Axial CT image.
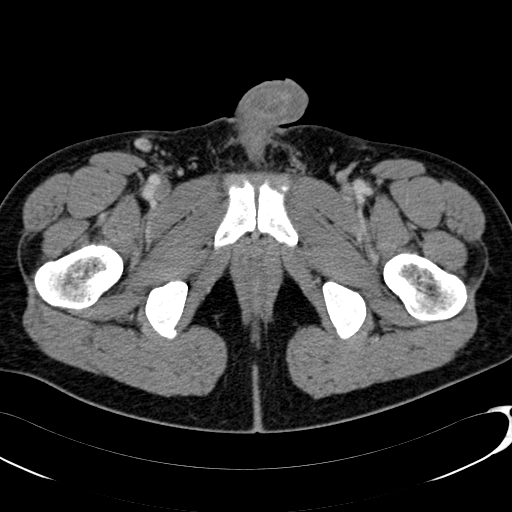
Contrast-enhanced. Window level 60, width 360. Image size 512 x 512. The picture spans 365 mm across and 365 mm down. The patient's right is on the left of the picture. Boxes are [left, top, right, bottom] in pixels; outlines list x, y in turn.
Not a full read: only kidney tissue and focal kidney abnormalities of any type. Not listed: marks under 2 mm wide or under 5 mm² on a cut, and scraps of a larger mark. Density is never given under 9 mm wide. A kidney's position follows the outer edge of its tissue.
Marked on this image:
The slice lies below the level of the kidneys, by about 24 cm; no kidney tissue is cut.